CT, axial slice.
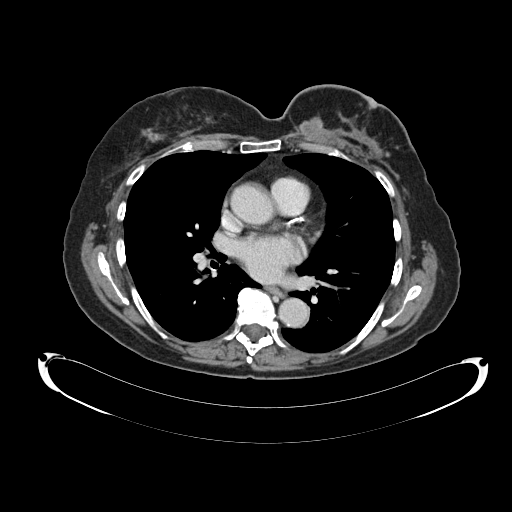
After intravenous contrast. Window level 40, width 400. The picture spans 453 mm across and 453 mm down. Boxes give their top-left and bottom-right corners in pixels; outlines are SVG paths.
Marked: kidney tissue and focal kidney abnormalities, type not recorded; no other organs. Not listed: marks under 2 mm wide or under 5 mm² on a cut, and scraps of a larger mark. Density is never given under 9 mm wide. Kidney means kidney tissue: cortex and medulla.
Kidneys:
No kidney is on this slice, which lies about 13 cm above the level of the kidneys.